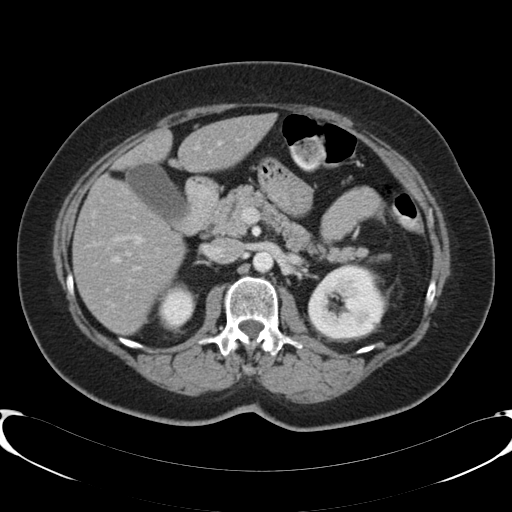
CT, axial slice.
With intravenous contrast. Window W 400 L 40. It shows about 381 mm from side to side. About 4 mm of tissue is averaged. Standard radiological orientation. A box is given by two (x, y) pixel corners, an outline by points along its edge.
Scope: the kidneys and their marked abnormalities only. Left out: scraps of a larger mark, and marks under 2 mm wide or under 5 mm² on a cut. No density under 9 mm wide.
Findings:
Right kidney (158, 286)-(196, 327). Left kidney tissue: (307, 264)-(385, 344).